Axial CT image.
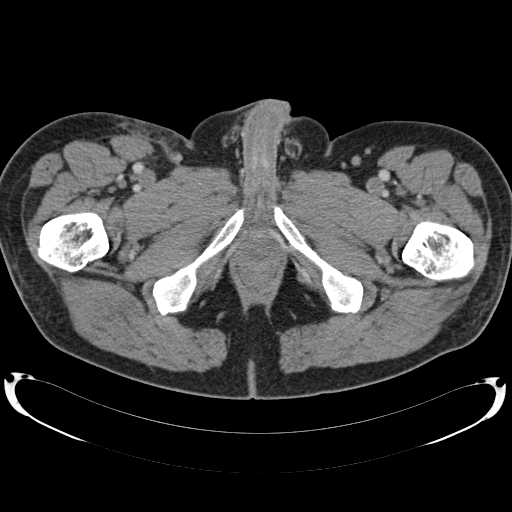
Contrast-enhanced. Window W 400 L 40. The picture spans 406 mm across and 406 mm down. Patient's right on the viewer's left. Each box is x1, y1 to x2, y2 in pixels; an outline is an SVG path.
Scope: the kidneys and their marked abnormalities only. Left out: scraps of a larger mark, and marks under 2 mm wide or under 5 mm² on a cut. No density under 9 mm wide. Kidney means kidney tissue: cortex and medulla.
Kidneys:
No kidney is on this slice, which lies roughly 24 cm below the level of the kidneys.